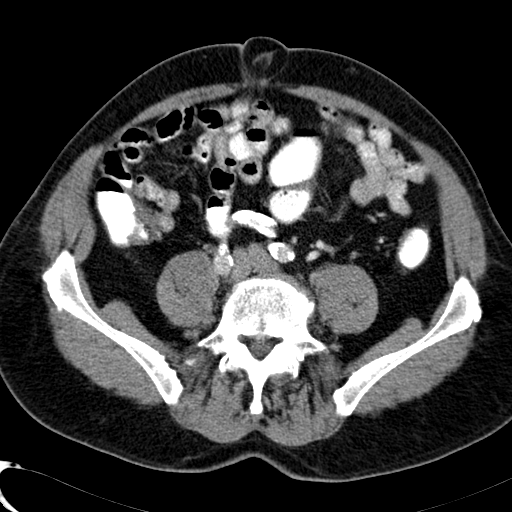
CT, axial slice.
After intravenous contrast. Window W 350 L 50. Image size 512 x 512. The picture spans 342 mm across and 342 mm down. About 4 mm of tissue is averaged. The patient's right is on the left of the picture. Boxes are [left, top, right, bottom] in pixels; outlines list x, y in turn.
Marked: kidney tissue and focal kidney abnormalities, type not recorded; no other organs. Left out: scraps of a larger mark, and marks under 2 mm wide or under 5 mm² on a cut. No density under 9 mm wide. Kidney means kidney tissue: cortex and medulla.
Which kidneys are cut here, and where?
This slice is roughly 3 cm below the level of the kidneys and shows no kidney.
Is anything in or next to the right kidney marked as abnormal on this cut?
No.
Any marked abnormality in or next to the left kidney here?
No.